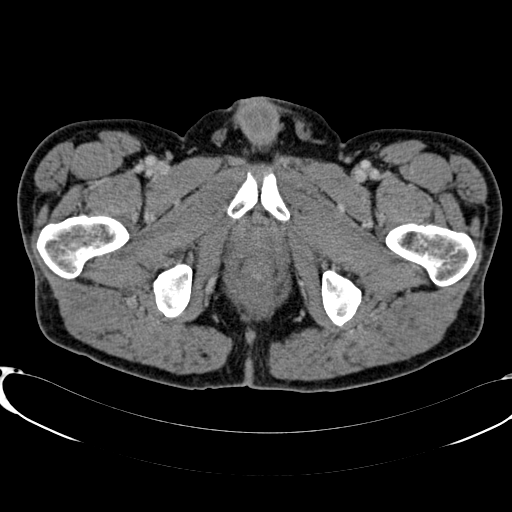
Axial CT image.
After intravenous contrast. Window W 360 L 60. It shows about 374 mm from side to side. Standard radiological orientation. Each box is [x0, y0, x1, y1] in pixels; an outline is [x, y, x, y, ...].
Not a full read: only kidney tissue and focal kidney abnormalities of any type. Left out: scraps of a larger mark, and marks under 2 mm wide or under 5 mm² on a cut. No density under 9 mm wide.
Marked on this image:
This slice is roughly 23 cm below the level of the kidneys and shows no kidney.